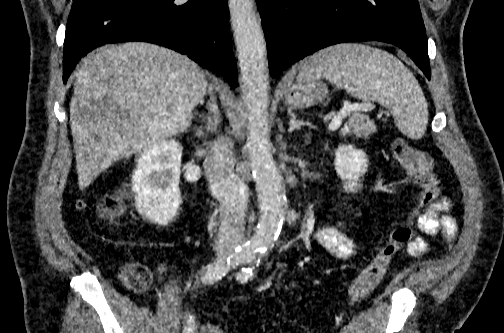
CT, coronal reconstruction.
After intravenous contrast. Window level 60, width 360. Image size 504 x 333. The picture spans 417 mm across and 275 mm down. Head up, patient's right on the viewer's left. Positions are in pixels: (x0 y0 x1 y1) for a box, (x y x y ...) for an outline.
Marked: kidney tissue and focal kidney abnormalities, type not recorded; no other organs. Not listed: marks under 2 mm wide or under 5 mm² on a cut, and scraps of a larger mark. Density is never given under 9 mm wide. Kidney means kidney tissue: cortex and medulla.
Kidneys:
The right renal parenchyma is at (130 137 183 226). The left renal parenchyma is at (334 143 370 194).
No focal abnormality is recorded in either kidney on this cut.